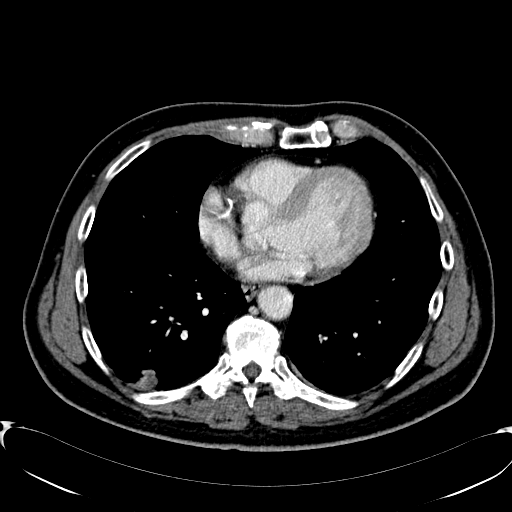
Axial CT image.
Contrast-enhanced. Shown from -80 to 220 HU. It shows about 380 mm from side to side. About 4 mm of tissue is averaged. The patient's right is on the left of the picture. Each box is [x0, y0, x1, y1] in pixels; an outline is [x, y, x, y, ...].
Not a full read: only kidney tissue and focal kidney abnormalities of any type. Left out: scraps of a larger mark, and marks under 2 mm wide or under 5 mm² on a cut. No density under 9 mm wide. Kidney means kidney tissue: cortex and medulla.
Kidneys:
This slice is roughly 9 cm above the level of the kidney and shows no kidney.